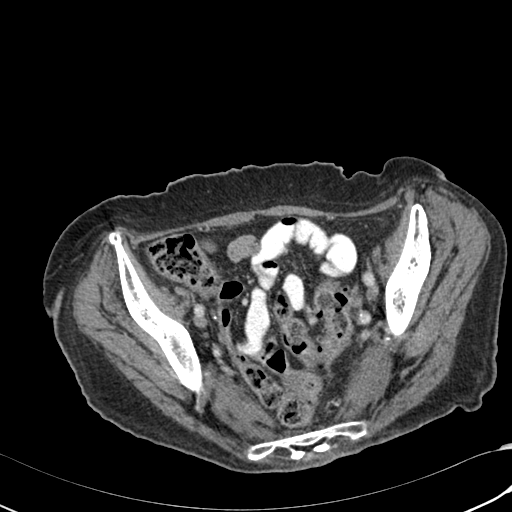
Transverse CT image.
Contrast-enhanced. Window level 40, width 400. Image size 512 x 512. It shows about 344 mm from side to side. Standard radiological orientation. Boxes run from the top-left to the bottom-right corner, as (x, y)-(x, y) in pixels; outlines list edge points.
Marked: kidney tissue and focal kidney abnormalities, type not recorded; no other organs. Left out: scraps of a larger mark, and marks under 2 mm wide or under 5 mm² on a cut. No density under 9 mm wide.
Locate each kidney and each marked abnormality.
This slice is about 11 cm below the level of the kidneys and shows no kidney.